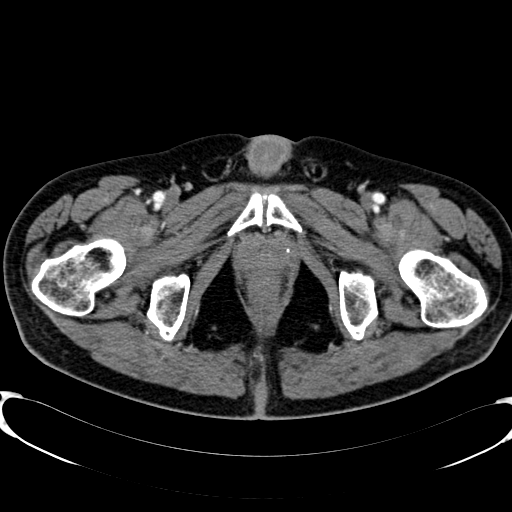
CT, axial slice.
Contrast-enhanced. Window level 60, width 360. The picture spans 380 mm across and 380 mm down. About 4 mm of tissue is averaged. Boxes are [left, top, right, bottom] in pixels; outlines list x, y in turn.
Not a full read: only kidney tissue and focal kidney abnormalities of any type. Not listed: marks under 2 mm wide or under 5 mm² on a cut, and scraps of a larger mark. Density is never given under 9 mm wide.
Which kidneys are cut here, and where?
This slice is roughly 22 cm below the level of the kidneys and shows no kidney.
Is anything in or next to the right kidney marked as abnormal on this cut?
No.
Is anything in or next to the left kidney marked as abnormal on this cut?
No.